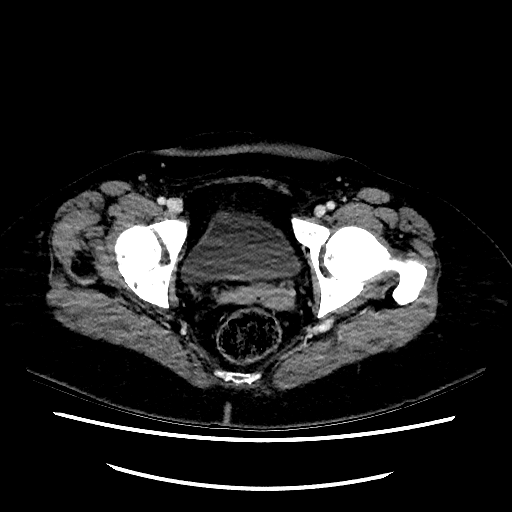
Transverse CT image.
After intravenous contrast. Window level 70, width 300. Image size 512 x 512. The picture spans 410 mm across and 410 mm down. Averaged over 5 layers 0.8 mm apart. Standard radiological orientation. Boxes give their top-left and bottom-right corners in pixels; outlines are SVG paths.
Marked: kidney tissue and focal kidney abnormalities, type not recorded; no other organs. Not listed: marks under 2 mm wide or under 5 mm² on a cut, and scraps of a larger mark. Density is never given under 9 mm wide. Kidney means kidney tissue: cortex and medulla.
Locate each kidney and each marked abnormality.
This slice is roughly 12 cm below the level of the kidneys and shows no kidney.